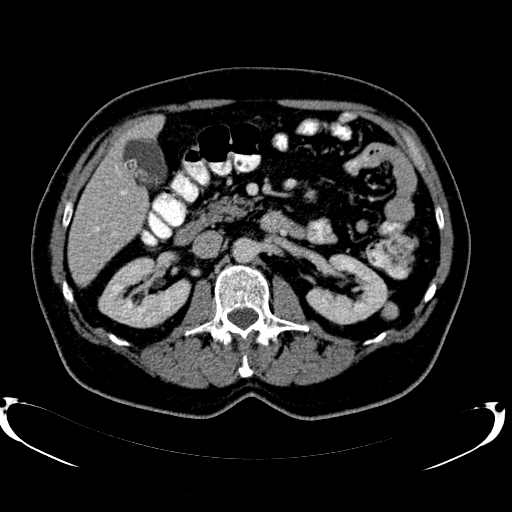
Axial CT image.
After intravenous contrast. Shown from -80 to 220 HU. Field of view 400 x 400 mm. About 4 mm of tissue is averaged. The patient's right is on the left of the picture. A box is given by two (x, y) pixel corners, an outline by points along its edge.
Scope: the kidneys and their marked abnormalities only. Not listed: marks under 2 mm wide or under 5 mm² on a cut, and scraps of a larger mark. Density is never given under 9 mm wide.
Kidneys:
Right kidney tissue: outline (143, 257) (150, 257) (154, 260) (151, 273) (146, 278) (142, 279) (140, 282) (130, 285) (125, 290) (123, 296) (126, 299) (135, 304) (139, 304) (147, 297) (162, 293) (167, 289) (171, 288) (174, 284) (182, 281) (189, 283) (189, 293) (186, 301) (179, 309) (159, 324) (151, 326) (127, 325) (101, 312) (99, 309) (99, 302) (106, 286) (115, 273) (129, 262), at the level of its interpolar region. Left kidney tissue: outline (338, 254) (360, 261) (368, 268) (375, 271) (383, 280) (388, 291) (388, 298) (385, 304) (378, 312) (363, 321) (356, 322) (353, 324) (337, 324) (327, 319) (318, 313) (307, 301) (308, 292) (314, 289) (322, 290) (326, 294) (334, 298) (345, 298) (350, 301) (356, 301) (360, 299) (362, 296) (362, 290) (357, 283) (356, 277) (345, 271) (342, 272) (334, 269) (331, 264) (332, 257); the slice crosses its interpolar region.
| Finding | Site and notes | Size | Density | Location |
|---|---|---|---|---|
| focal lesion, left kidney | lateral part | 14 by 13 mm | about 85 HU inside, darker than the nearby kidney tissue (about 115 HU) | (382, 301)-(400, 321) |
The right kidney shows no marked focal lesion here.